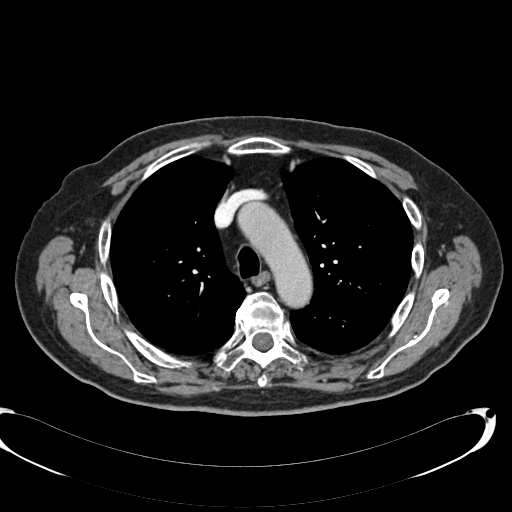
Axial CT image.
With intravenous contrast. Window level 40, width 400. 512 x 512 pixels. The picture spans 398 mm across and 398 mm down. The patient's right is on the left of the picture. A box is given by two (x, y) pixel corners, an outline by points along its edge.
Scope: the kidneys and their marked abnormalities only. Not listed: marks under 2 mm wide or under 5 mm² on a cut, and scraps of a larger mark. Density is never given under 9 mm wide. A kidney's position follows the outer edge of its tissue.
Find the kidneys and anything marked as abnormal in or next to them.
No kidney is on this slice, which lies roughly 19 cm above the level of the kidneys.